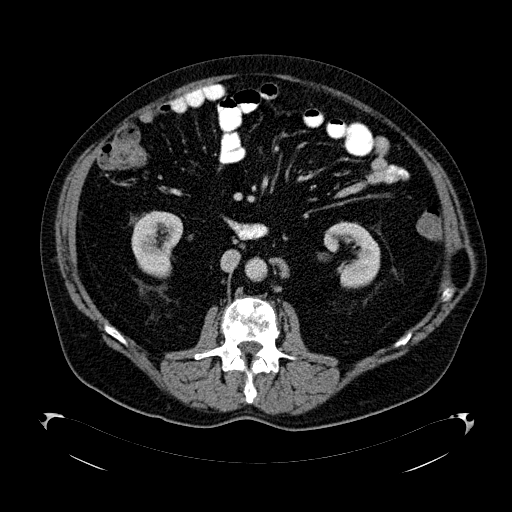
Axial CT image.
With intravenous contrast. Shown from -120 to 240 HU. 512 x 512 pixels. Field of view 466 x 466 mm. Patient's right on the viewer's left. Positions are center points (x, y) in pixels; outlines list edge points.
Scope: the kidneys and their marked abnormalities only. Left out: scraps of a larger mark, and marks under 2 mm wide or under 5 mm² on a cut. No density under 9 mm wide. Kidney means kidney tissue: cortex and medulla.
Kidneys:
Right kidney tissue: outline (151, 212) (173, 213) (178, 216) (183, 223) (183, 234) (177, 245) (172, 250) (169, 260) (169, 262) (172, 265) (172, 272) (166, 278) (160, 278) (145, 272) (137, 262) (132, 247) (132, 236) (136, 224) (139, 220) (144, 218). Left kidney tissue: outline (341, 222) (356, 223) (362, 226) (372, 236) (373, 240) (380, 250) (380, 263) (375, 278) (365, 285) (359, 287) (342, 287) (340, 277) (344, 268) (349, 263) (358, 259) (359, 247) (353, 242) (343, 241) (340, 244) (339, 250) (336, 252) (331, 252) (324, 245) (324, 235) (326, 231) (333, 225).
Focal abnormality of the right kidney, anterior part, 9 mm, at center (162, 225).
No focal abnormality is marked in the left kidney on this image.